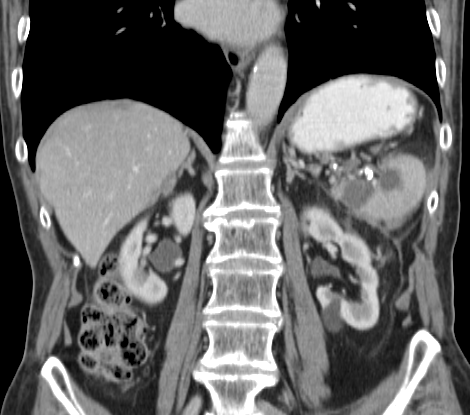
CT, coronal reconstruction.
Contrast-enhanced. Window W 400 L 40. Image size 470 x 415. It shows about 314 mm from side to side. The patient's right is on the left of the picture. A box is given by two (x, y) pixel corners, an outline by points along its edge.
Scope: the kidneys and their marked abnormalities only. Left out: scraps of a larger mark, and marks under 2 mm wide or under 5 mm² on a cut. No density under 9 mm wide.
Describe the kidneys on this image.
Right kidney tissue: in two parts, outline (141, 220) (146, 221) (146, 226) (144, 233) (142, 235) (141, 246) (139, 248) (138, 267) (146, 276) (151, 272) (157, 274) (166, 285) (166, 295) (163, 301) (156, 305) (147, 304) (137, 297) (129, 295) (125, 290) (125, 284) (119, 269) (119, 257) (121, 254) (122, 246) (132, 229) and outline (182, 195) (190, 195) (195, 200) (195, 218) (193, 221) (192, 228) (188, 234) (180, 234) (177, 230) (176, 226) (172, 223) (170, 219) (171, 207) (173, 202) (178, 197). Left kidney tissue: outline (312, 208) (320, 209) (322, 212) (329, 214) (343, 229) (356, 236) (364, 242) (369, 248) (372, 258) (372, 264) (378, 274) (379, 279) (379, 285) (377, 288) (379, 299) (379, 318) (374, 326) (366, 331) (359, 331) (351, 326) (344, 325) (344, 320) (339, 314) (341, 308) (340, 299) (332, 299) (329, 305) (323, 310) (320, 305) (317, 295) (317, 288) (321, 286) (326, 286) (333, 292) (352, 301) (361, 292) (361, 287) (359, 282) (359, 273) (357, 269) (346, 260) (342, 254) (340, 246) (337, 243) (330, 240) (314, 240) (311, 234) (304, 232) (304, 214) (309, 209).
23 by 16 mm focal lesion of the left kidney, medial lower pole, at (320, 298)-(345, 335); about 0 HU inside, near water density.
No focal abnormality is marked in the right kidney on this image.